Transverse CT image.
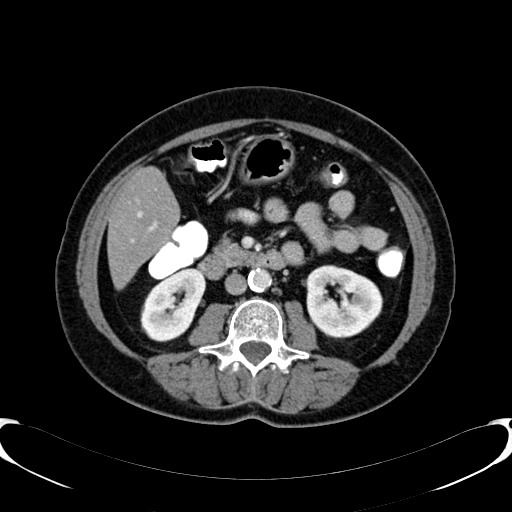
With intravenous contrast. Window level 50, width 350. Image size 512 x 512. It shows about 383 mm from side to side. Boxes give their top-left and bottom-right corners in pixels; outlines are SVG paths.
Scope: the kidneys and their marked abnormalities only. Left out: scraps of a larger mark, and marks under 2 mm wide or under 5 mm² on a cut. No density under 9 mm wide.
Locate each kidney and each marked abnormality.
Right kidney tissue: x1=140 y1=267 x2=208 y2=344. Left kidney tissue: x1=305 y1=263 x2=384 y2=339.
No focal abnormality is marked in the right kidney on this image.